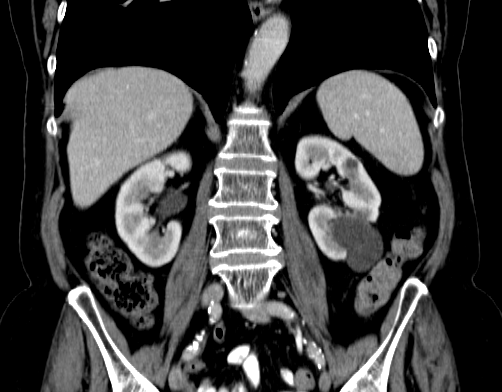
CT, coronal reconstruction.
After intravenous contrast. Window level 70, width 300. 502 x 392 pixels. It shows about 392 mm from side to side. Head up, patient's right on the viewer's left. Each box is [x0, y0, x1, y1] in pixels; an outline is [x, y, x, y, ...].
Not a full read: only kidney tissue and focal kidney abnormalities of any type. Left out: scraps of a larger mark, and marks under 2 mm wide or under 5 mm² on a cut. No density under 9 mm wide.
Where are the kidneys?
Right kidney tissue: [114, 151, 191, 271]. Left kidney tissue: in two parts, outline [310, 136, 325, 137, 336, 141, 353, 153, 357, 159, 355, 160, 350, 158, 346, 162, 345, 164, 348, 169, 355, 169, 358, 166, 358, 162, 360, 161, 362, 163, 368, 175, 379, 191, 381, 197, 379, 215, 376, 222, 377, 230, 371, 226, 370, 222, 365, 218, 365, 215, 362, 212, 348, 213, 348, 207, 344, 203, 344, 191, 347, 190, 349, 187, 348, 182, 339, 175, 338, 171, 333, 165, 331, 165, 327, 169, 322, 169, 316, 177, 309, 180, 302, 178, 299, 175, 294, 165, 298, 143, 300, 140] and outline [318, 205, 329, 206, 339, 214, 339, 217, 335, 218, 333, 221, 330, 222, 332, 223, 331, 235, 335, 238, 336, 243, 339, 246, 345, 248, 346, 257, 344, 259, 335, 260, 329, 258, 318, 246, 313, 236, 309, 223, 309, 213, 314, 207].
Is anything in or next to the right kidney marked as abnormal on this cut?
No. No focal lesion is recorded in the right kidney on this cut.
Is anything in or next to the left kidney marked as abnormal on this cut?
Yes. The left kidney has a focal lesion of 4.9 x 3.2 cm, lateral lower pole, outline [361, 212, 365, 214, 365, 217, 369, 219, 371, 225, 378, 232, 382, 241, 383, 249, 380, 258, 368, 271, 364, 273, 356, 273, 352, 270, 346, 261, 345, 249, 338, 246, 336, 244, 336, 241, 331, 236, 332, 224, 330, 221, 332, 221, 335, 217, 343, 216, 347, 213]; mean about 15 HU, near water density, lower than the kidney tissue beside it (about 105 HU). The left kidney has a focal lesion of 1.1 x 1.0 cm, lateral part, at [344, 157, 359, 171]; average density 15 HU, close to water in density.